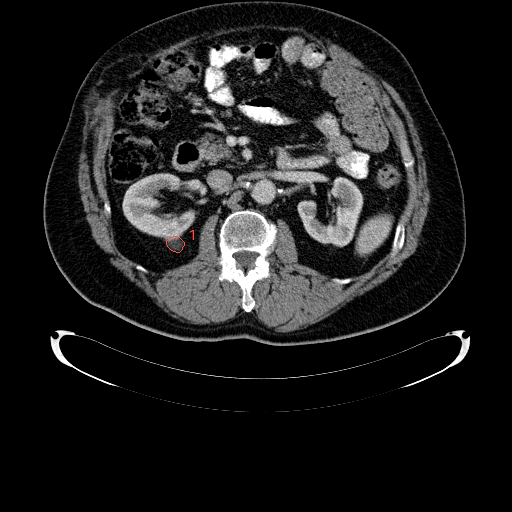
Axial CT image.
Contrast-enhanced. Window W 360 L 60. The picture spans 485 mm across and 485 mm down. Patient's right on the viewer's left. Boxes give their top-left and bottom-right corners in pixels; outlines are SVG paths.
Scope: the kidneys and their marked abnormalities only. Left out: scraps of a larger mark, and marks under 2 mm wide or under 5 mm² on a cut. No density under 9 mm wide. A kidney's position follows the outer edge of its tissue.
Right kidney tissue: x1=121 y1=172 x2=197 y2=242, cut through its middle third. The left renal parenchyma is at x1=296 y1=175 x2=365 y2=249.
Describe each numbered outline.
1. The right kidney has an abnormality of 14 x 12 mm, posteromedial part, mean about -10 HU, hypodense to the adjacent parenchyma (110 HU).